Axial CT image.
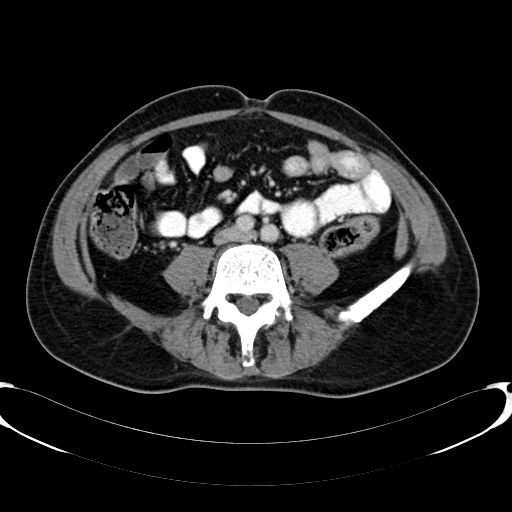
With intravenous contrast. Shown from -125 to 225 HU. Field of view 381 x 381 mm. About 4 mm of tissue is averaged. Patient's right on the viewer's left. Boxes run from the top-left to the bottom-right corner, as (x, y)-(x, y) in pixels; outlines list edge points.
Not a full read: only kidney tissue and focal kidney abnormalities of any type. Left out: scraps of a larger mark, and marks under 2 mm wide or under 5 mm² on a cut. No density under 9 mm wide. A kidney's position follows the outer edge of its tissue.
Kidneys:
This slice is roughly 3 cm below the level of the kidneys and shows no kidney.